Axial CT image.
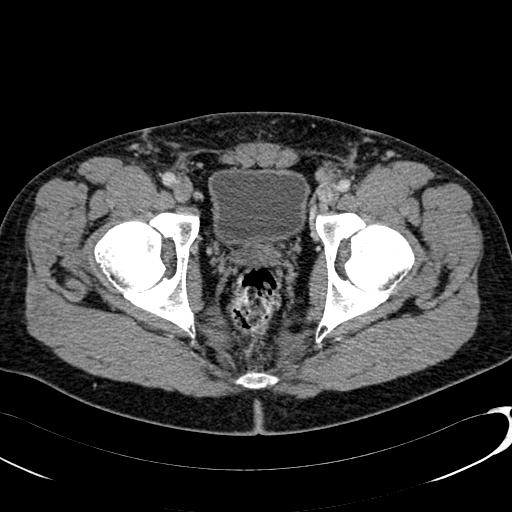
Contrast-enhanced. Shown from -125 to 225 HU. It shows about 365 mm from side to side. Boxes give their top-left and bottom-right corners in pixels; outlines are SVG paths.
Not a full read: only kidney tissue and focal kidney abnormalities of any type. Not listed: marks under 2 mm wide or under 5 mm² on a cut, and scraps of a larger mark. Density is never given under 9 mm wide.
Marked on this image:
No kidney is on this slice, which lies roughly 19 cm below the level of the kidneys.